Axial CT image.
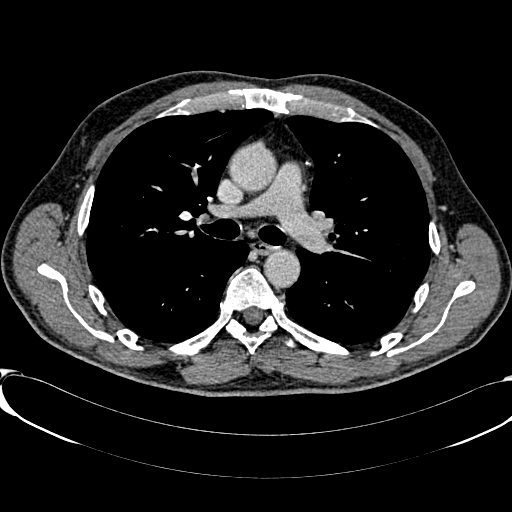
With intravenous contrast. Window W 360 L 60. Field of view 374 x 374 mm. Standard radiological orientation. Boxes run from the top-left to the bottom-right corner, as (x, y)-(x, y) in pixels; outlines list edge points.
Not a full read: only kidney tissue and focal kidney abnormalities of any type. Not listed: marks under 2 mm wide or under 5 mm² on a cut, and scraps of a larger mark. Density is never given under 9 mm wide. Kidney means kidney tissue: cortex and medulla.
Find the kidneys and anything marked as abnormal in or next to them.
No kidney is on this slice, which lies roughly 15 cm above the level of the kidneys.